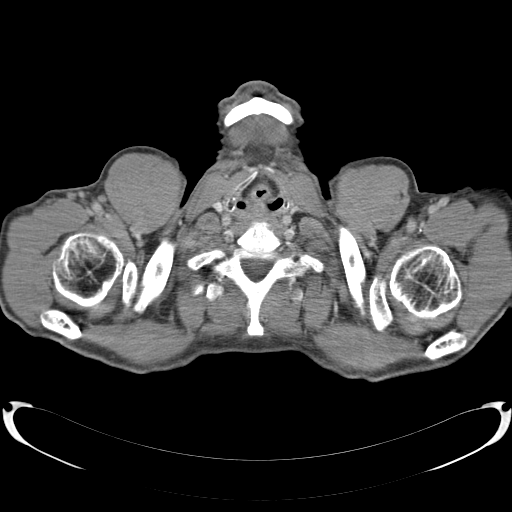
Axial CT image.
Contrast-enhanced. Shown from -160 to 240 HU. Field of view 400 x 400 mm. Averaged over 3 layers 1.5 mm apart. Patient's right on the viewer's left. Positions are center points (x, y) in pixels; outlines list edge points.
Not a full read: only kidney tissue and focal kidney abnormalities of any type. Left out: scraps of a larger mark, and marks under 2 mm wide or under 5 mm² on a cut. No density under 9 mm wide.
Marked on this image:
No kidney is on this slice, which lies roughly 23 cm above the level of the kidneys.